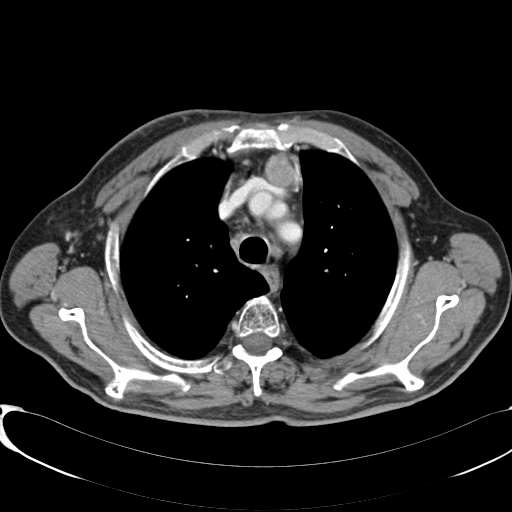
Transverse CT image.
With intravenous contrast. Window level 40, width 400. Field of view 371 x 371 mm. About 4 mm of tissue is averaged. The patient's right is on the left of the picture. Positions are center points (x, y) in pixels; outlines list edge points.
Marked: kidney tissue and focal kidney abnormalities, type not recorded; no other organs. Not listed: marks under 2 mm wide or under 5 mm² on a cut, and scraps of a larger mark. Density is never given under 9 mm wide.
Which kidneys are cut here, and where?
No kidney is on this slice, which lies about 20 cm above the level of the kidneys.
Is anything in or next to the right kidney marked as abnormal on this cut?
No.
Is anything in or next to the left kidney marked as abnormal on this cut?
No.